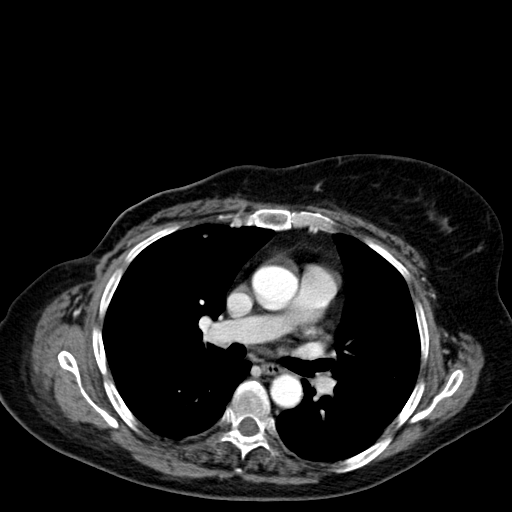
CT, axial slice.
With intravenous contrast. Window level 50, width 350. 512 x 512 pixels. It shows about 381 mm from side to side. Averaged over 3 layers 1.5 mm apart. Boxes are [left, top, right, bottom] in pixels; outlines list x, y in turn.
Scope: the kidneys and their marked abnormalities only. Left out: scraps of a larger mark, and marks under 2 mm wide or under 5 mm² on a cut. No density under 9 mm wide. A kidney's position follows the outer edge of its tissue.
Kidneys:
No kidney is on this slice, which lies roughly 12 cm above the level of the kidneys.